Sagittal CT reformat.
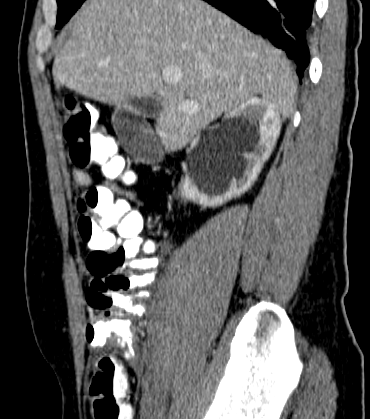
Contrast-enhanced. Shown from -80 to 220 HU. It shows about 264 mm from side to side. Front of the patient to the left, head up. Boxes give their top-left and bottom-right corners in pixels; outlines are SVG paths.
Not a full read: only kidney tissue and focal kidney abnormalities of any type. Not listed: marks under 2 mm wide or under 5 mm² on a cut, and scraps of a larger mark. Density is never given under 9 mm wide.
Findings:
The right renal parenchyma is at x1=179 y1=97 x2=284 y2=208.
No abnormality is recorded in the right kidney on this cut.